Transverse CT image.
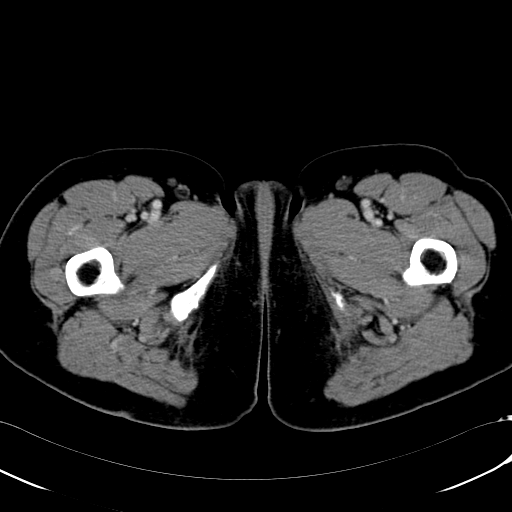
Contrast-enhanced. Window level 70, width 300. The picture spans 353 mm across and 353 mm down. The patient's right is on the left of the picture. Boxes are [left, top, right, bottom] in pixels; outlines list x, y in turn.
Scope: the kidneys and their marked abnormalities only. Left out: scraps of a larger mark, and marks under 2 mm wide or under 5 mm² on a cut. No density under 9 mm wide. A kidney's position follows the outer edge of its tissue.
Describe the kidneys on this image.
No kidney is on this slice, which lies about 23 cm below the level of the kidneys.